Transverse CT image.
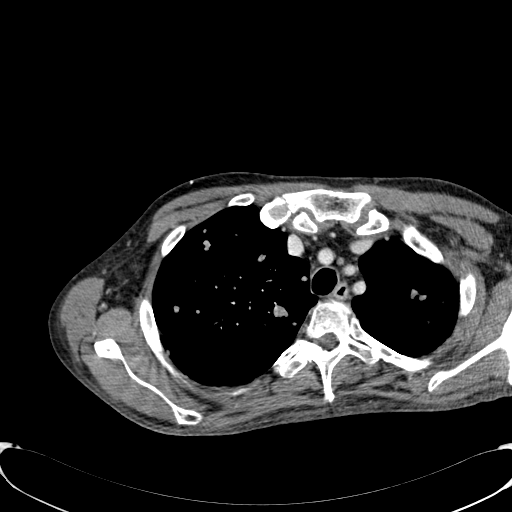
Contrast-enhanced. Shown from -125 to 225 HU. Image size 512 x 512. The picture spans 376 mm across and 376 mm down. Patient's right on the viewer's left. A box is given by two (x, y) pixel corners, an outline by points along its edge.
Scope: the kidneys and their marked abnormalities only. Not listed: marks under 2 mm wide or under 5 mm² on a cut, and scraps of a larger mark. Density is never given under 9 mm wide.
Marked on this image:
No kidney is on this slice, which lies roughly 21 cm above the level of the kidneys.